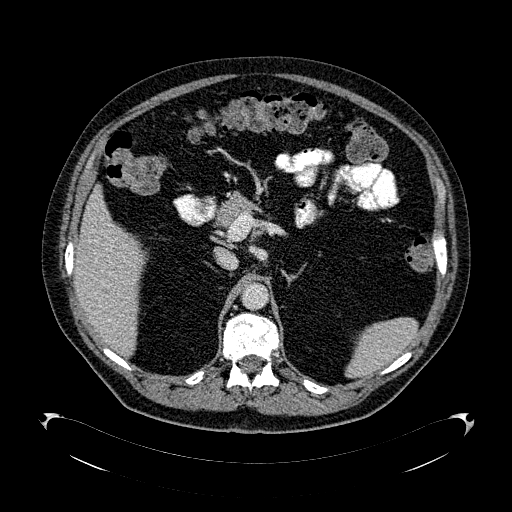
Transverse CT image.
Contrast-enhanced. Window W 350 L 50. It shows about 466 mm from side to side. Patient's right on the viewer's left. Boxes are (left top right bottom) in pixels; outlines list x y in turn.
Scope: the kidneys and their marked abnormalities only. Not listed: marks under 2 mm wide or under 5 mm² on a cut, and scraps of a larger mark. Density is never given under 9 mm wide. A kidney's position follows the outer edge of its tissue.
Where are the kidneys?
This slice is less than 3 cm above the level of the kidneys and shows no kidney.
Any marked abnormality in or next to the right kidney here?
No.
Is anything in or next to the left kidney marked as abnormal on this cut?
No.